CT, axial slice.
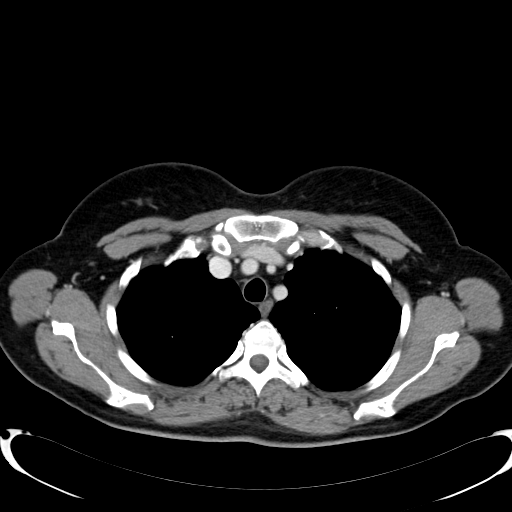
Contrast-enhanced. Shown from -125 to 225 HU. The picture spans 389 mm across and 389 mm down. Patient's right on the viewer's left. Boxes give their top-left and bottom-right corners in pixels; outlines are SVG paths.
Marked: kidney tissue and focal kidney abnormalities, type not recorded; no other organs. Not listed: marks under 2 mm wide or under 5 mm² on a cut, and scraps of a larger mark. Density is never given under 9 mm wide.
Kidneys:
This slice is about 20 cm above the level of the kidneys and shows no kidney.